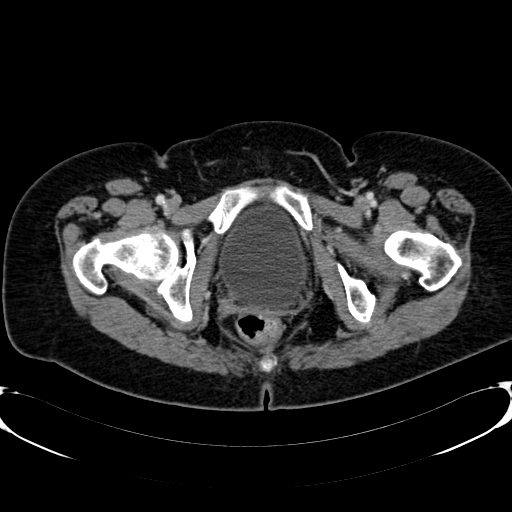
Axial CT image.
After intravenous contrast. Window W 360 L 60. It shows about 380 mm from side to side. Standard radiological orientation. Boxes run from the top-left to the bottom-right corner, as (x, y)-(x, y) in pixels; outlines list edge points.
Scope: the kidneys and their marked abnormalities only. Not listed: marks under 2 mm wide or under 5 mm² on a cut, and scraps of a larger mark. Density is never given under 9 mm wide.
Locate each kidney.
The slice lies below the level of the kidney, by roughly 17 cm; no kidney tissue is cut.
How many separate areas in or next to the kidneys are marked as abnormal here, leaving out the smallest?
None.